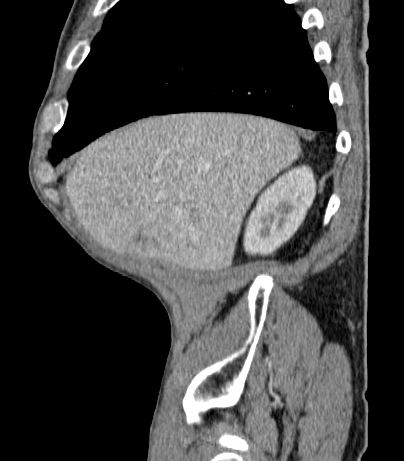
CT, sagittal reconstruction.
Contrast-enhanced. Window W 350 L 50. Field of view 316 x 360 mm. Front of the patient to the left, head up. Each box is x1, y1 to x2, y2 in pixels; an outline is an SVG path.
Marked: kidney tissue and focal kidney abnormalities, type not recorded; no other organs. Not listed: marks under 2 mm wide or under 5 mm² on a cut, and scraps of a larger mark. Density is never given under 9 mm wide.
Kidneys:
The right renal parenchyma is at x1=242 y1=165 x2=318 y2=257.
No focal abnormality is marked in the right kidney on this image.